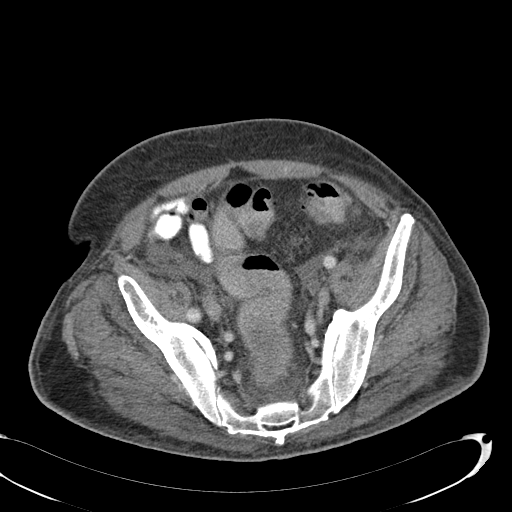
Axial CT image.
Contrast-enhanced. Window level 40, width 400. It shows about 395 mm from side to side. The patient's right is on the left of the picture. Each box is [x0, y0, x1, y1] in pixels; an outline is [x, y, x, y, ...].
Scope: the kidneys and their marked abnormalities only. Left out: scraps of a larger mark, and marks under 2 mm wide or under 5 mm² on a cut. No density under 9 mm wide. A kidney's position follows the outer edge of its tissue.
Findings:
The slice lies below the level of the kidneys, by roughly 6 cm; no kidney tissue is cut.